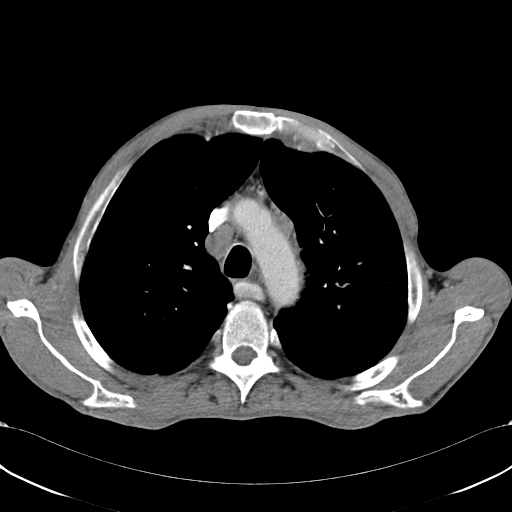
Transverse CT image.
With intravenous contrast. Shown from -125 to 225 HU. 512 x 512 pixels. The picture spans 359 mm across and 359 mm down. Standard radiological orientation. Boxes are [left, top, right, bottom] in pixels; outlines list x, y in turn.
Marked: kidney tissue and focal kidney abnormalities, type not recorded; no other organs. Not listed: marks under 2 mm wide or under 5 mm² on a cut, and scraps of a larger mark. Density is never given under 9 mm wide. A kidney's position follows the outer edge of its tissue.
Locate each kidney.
No kidney is on this slice, which lies roughly 24 cm above the level of the kidney.
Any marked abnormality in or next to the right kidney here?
No.
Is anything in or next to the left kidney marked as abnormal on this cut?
No.